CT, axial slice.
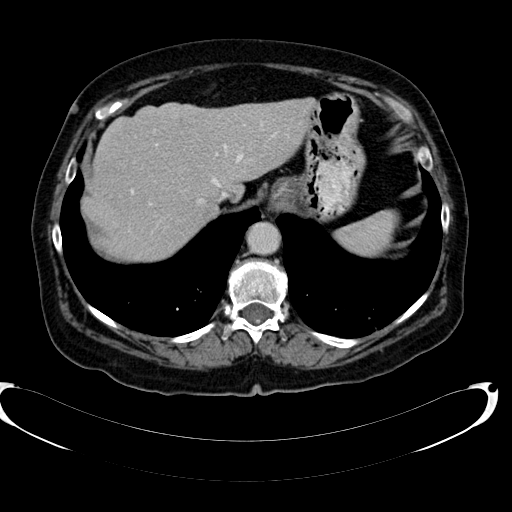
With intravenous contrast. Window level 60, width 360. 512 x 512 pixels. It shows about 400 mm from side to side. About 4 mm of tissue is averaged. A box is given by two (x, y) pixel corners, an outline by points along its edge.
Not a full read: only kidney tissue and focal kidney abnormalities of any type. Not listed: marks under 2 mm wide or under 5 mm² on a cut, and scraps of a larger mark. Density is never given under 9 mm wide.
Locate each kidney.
The slice lies above the level of the kidneys, by roughly 4 cm; no kidney tissue is cut.
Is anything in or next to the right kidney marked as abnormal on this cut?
No.
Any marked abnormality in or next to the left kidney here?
No.